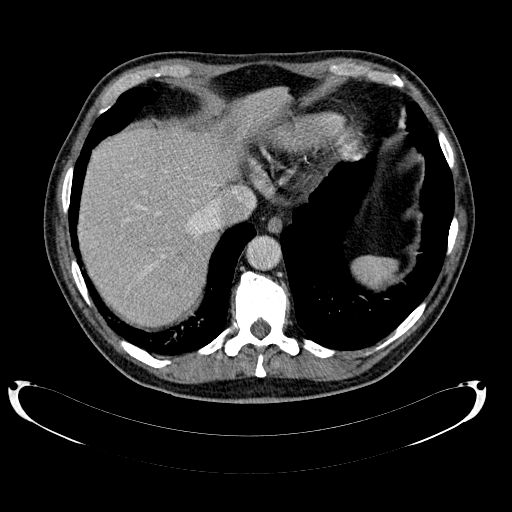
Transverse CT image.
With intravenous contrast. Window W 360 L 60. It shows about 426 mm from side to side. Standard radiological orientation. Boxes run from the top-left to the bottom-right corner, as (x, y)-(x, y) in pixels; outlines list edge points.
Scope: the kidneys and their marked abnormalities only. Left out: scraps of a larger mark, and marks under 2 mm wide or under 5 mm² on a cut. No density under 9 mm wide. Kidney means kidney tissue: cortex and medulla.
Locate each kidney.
This slice is roughly 4 cm above the level of the kidneys and shows no kidney.
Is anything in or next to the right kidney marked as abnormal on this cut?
No.
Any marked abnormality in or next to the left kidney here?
No.